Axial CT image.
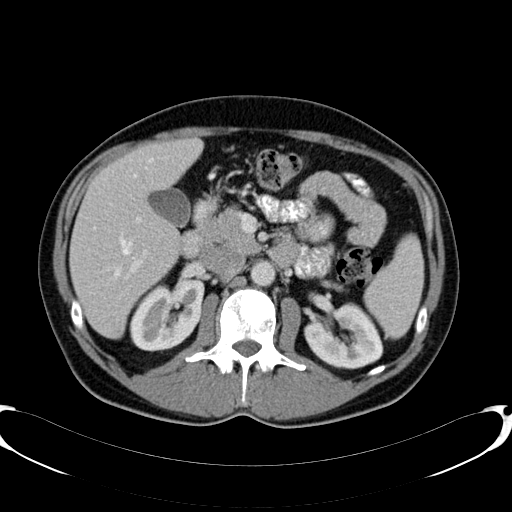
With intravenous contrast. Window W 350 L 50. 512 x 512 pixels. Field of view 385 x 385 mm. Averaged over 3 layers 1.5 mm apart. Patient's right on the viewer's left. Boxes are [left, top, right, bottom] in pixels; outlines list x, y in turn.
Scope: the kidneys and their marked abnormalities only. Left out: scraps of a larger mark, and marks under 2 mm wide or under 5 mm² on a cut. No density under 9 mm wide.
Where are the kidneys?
Right kidney [129, 279, 207, 353]. The left renal parenchyma is at [303, 303, 385, 370], at the level of its mid portion.
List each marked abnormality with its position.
No focal abnormality is marked in either kidney on this image.